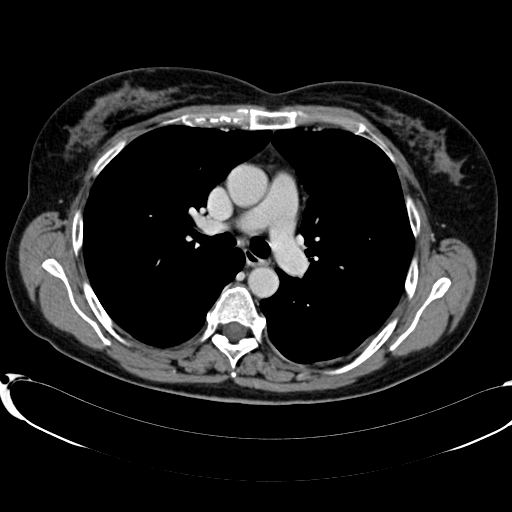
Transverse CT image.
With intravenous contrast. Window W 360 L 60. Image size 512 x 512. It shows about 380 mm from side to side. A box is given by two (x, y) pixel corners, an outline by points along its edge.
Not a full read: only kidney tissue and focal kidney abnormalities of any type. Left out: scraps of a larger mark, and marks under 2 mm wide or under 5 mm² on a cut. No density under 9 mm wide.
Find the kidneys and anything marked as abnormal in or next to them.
The slice lies above the level of the kidneys, by about 18 cm; no kidney tissue is cut.